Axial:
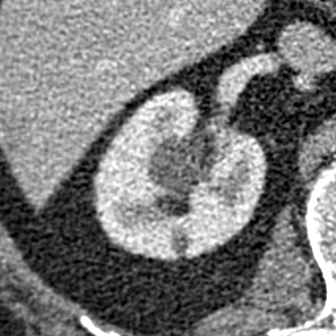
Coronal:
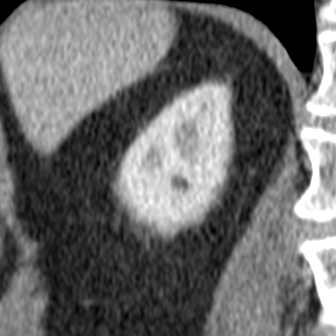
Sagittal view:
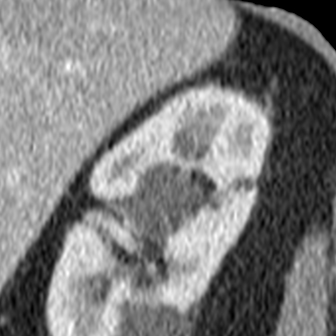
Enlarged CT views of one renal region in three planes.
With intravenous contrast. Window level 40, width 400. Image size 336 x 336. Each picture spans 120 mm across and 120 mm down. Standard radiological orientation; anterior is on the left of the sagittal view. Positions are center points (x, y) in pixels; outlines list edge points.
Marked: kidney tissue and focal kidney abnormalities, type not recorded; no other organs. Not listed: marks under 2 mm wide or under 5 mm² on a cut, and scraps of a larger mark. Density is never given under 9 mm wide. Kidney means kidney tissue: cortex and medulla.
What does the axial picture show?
Right kidney tissue: outline (176, 91) (192, 95) (194, 120) (192, 123) (192, 130) (189, 131) (186, 138) (174, 140) (172, 144) (162, 146) (155, 157) (155, 161) (153, 163) (153, 180) (164, 193) (159, 195) (155, 203) (171, 217) (183, 217) (185, 213) (191, 211) (192, 203) (194, 198) (198, 196) (200, 188) (205, 187) (212, 182) (214, 166) (218, 164) (220, 152) (224, 150) (224, 144) (228, 134) (232, 132) (245, 134) (247, 138) (257, 140) (258, 145) (265, 154) (265, 163) (267, 167) (265, 170) (265, 185) (262, 186) (257, 207) (254, 208) (251, 217) (249, 217) (245, 225) (243, 225) (232, 238) (227, 239) (224, 244) (215, 246) (212, 250) (202, 252) (200, 256) (189, 256) (188, 249) (192, 243) (190, 234) (174, 233) (171, 238) (171, 247) (176, 252) (174, 258) (140, 256) (137, 252) (133, 252) (124, 246) (116, 244) (108, 236) (105, 228) (102, 226) (100, 215) (98, 213) (98, 172) (102, 158) (106, 155) (108, 148) (111, 147) (112, 140) (115, 137) (116, 132) (125, 125) (125, 121) (130, 118) (142, 104) (146, 104) (147, 101) (154, 98) (155, 95).
Focal lesion of the right kidney, posterior part, 10 by 8 mm, at center (181, 245).
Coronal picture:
Right kidney tissue: outline (208, 81) (225, 83) (231, 93) (231, 156) (228, 160) (228, 172) (223, 190) (200, 223) (191, 225) (170, 237) (161, 237) (156, 233) (148, 232) (143, 225) (137, 224) (132, 215) (122, 206) (116, 193) (119, 169) (127, 151) (137, 136) (145, 129) (147, 124) (159, 115) (174, 99) (186, 91).
The right kidney has a focal lesion of 8 by 7 mm, at center (180, 182).
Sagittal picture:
Right kidney tissue: in two parts, outline (86, 217) (98, 218) (102, 238) (106, 244) (109, 255) (109, 263) (97, 280) (100, 296) (102, 299) (104, 299) (116, 285) (122, 286) (125, 294) (125, 299) (120, 309) (118, 332) (116, 335) (53, 335) (47, 315) (47, 302) (53, 276) (58, 267) (61, 252) (65, 247) (67, 236) (72, 227) and outline (210, 82) (239, 91) (246, 98) (264, 109) (270, 125) (270, 139) (266, 144) (266, 160) (258, 178) (239, 175) (232, 181) (233, 188) (236, 191) (254, 190) (256, 192) (256, 199) (244, 229) (232, 249) (221, 262) (217, 273) (212, 278) (211, 283) (201, 295) (195, 306) (194, 320) (193, 323) (190, 323) (187, 316) (179, 310) (170, 305) (162, 304) (155, 299) (148, 299) (149, 294) (166, 279) (168, 268) (167, 246) (172, 234) (175, 233) (181, 225) (198, 213) (200, 208) (210, 200) (216, 189) (216, 186) (201, 165) (203, 157) (202, 152) (197, 151) (193, 153) (185, 151) (174, 159) (170, 165) (161, 166) (155, 170) (130, 196) (117, 200) (102, 200) (97, 198) (93, 194) (92, 190) (92, 176) (93, 170) (101, 158) (148, 117) (155, 115) (169, 100) (177, 97) (186, 90) (202, 86) (partly outside the picture).
Right renal focal lesion, at center (153, 316); cut off by the picture's edge. Focal lesion of the right kidney, posterior part, 9 by 6 mm, at center (244, 183).
Axial center (181, 245), coronal center (180, 182) and sagittal center (244, 183) show the same focal lesion: right kidney, posterior part, at the junction of the mid portion and upper pole, 8 x 9 x 7 mm (transverse x AP x craniocaudal).